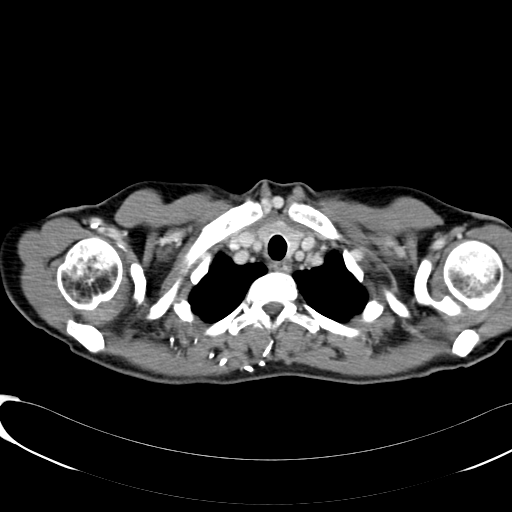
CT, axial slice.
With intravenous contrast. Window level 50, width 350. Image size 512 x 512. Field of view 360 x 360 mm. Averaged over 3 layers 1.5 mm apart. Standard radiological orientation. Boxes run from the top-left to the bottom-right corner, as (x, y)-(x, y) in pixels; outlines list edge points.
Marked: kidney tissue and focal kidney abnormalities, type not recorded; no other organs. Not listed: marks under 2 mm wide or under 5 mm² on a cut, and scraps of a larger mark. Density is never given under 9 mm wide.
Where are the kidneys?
This slice is about 24 cm above the level of the kidneys and shows no kidney.
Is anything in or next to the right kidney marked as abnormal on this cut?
No.
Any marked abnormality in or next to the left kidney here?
No.